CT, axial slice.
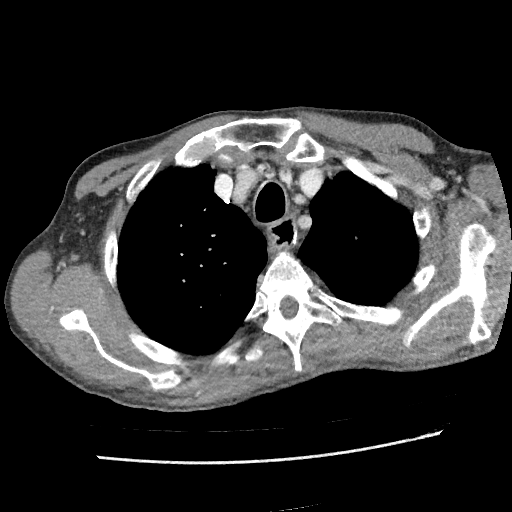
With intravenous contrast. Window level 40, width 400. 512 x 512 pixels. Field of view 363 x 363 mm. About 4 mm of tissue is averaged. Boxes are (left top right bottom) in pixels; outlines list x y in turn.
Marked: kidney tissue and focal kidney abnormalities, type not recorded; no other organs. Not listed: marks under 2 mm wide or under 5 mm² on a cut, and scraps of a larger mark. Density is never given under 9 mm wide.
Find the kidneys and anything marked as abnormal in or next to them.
The slice lies above the level of the kidneys, by about 18 cm; no kidney tissue is cut.